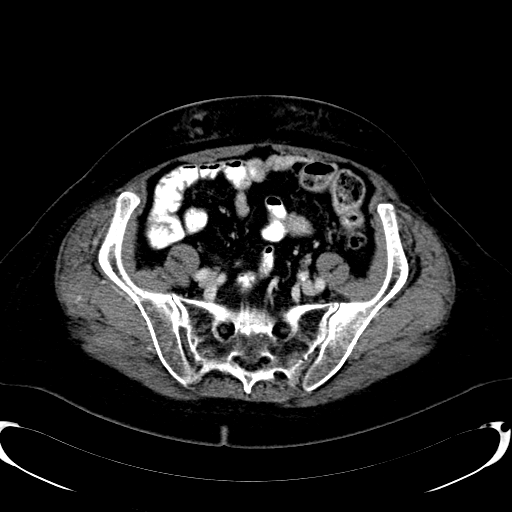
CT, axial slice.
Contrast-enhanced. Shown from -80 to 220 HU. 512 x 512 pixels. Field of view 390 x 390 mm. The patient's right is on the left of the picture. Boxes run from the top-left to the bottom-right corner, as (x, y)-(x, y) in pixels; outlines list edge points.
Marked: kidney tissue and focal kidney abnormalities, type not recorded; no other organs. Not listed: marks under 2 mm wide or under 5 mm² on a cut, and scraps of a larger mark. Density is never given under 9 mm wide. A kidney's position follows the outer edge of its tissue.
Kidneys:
The slice lies below the level of the kidney, by roughly 8 cm; no kidney tissue is cut.